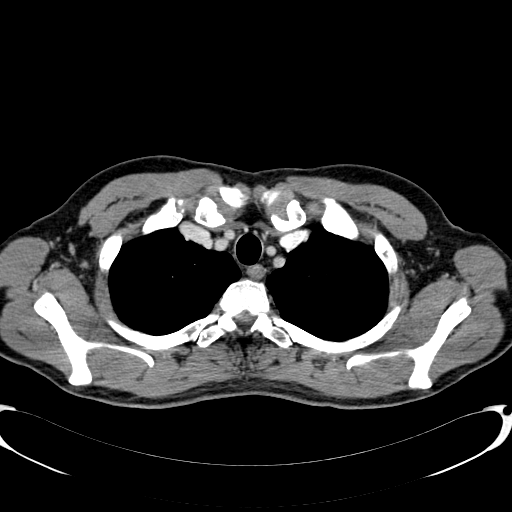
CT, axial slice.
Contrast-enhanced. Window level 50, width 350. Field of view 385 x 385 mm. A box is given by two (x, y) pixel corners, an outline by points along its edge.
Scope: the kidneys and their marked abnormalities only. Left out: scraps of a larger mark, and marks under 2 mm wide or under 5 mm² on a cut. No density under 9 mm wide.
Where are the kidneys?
No kidney is on this slice, which lies about 28 cm above the level of the kidneys.
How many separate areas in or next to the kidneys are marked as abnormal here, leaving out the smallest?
None.